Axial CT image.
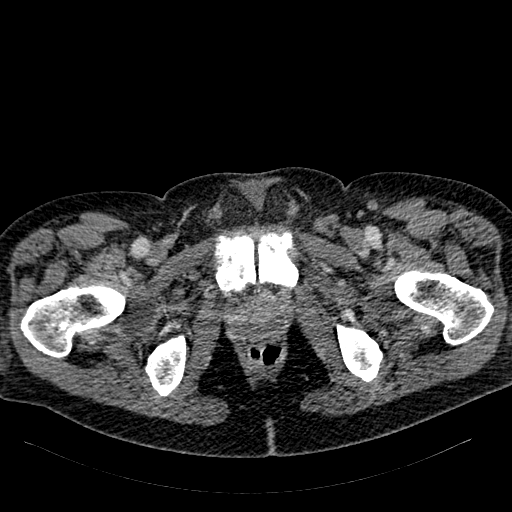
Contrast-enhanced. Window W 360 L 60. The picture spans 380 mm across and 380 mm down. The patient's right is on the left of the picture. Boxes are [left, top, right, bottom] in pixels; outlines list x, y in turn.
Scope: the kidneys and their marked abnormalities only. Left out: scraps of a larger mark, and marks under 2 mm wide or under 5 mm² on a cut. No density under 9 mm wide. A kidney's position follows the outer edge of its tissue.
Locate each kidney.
No kidney is on this slice, which lies about 20 cm below the level of the kidneys.
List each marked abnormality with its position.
None.